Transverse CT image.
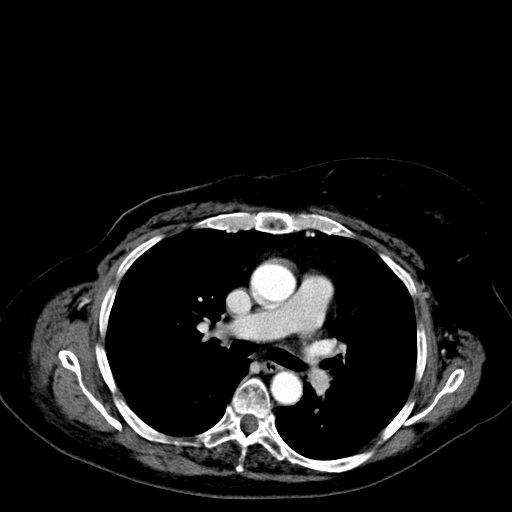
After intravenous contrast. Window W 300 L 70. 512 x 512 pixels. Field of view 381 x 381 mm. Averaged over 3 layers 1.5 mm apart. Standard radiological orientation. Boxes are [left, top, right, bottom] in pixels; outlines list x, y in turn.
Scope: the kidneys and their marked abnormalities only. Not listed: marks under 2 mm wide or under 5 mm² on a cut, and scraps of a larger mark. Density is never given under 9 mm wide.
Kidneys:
The slice lies above the level of the kidneys, by roughly 12 cm; no kidney tissue is cut.